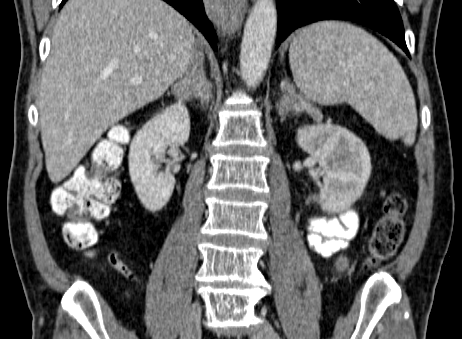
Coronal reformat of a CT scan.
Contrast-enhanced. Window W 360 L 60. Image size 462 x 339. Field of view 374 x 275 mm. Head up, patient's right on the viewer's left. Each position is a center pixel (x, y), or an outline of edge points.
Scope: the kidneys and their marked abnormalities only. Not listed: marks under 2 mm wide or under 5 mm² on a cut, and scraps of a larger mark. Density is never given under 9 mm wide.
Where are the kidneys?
Right kidney tissue: outline (172, 105) (185, 106) (189, 115) (190, 131) (185, 144) (173, 143) (164, 153) (162, 162) (159, 165) (170, 172) (175, 178) (176, 183) (173, 192) (170, 195) (169, 200) (164, 207) (162, 207) (159, 211) (149, 211) (142, 203) (142, 201) (139, 199) (137, 192) (134, 188) (131, 171) (129, 168) (129, 152) (138, 131) (160, 111) (167, 109). Left kidney tissue: outline (312, 124) (337, 124) (342, 128) (347, 128) (349, 131) (351, 131) (363, 141) (370, 154) (371, 174) (368, 185) (364, 190) (363, 196) (354, 204) (349, 207) (346, 207) (342, 211) (339, 211) (334, 215) (329, 215) (325, 211) (322, 211) (319, 207) (319, 186) (323, 182) (322, 168) (319, 166) (317, 160) (301, 150) (296, 142) (297, 131) (300, 128) (304, 128).
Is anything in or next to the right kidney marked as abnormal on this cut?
No. No abnormality is recorded in the right kidney on this cut.
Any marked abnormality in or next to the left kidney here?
No. No focal abnormality is marked in the left kidney on this image.